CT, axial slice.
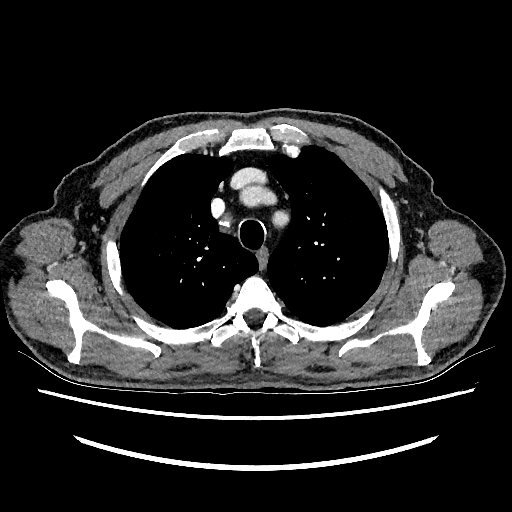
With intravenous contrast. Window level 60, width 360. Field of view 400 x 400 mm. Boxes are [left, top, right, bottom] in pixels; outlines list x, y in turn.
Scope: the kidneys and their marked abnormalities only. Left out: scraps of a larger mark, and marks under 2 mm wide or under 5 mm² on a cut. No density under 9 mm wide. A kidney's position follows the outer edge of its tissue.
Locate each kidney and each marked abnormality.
This slice is about 19 cm above the level of the kidneys and shows no kidney.